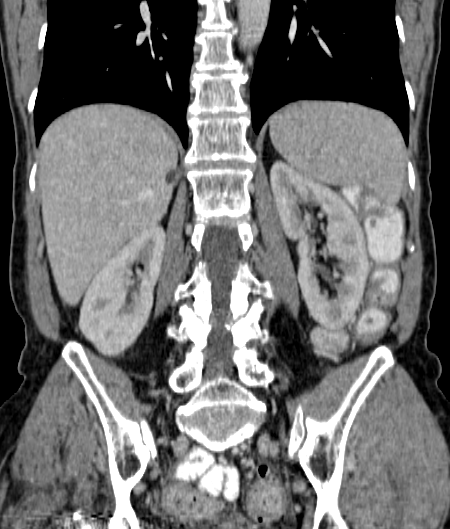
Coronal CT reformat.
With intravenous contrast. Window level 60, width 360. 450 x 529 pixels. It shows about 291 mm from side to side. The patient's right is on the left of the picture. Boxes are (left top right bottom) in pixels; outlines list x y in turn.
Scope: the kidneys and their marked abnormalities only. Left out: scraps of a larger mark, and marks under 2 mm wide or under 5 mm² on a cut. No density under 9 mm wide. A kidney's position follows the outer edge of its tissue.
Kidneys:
Right kidney tissue: outline (157 224 164 230 165 248 160 274 157 278 157 283 153 291 153 301 151 303 150 313 137 338 130 346 121 353 106 353 89 339 78 327 83 300 88 291 89 284 92 281 95 274 99 272 103 265 113 255 115 255 117 251 142 230). Left kidney tissue: outline (277 160 280 160 303 176 308 176 318 183 330 188 343 200 344 203 353 213 364 234 366 250 369 260 368 275 366 278 366 288 363 294 362 301 357 307 357 310 351 320 346 324 343 329 324 329 310 315 309 308 304 301 303 294 301 292 300 280 298 278 298 253 300 241 298 239 289 239 285 234 284 224 280 216 280 208 275 200 272 190 270 174 272 166).
No focal abnormality is marked in either kidney on this image.